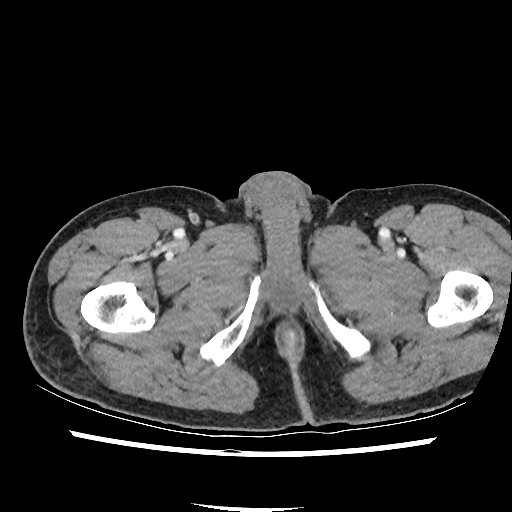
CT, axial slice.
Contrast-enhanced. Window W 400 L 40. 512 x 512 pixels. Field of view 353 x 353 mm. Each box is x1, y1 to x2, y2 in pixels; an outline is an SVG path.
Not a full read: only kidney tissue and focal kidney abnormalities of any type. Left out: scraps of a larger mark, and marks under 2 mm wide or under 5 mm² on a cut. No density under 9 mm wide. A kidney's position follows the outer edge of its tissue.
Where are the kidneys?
The slice lies below the level of the kidneys, by about 24 cm; no kidney tissue is cut.
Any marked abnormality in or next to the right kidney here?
No.
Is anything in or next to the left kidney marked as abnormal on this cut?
No.